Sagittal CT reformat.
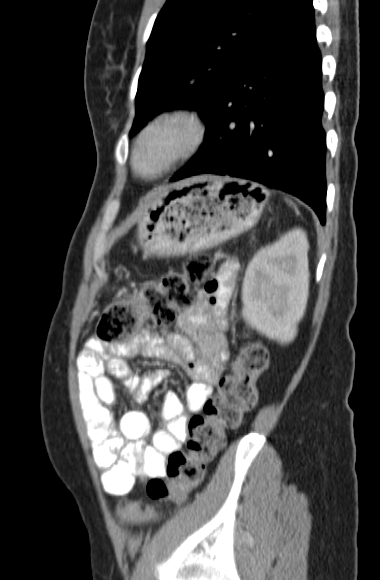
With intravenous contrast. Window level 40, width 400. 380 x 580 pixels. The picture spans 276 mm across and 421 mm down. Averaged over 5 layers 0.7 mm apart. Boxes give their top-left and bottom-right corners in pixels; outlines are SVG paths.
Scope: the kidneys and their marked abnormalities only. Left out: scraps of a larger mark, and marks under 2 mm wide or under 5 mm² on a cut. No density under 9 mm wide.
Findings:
Left kidney tissue: outline M291 229L303 230L308 241L307 256L308 269L310 273L308 280V299L304 309V316L298 325L296 335L289 343H279L268 338L259 331L253 329L242 316L243 302L241 299L244 285L243 279L245 276L246 269L252 259L251 257L260 249L276 241Z.
No focal abnormality is marked in the left kidney on this image.